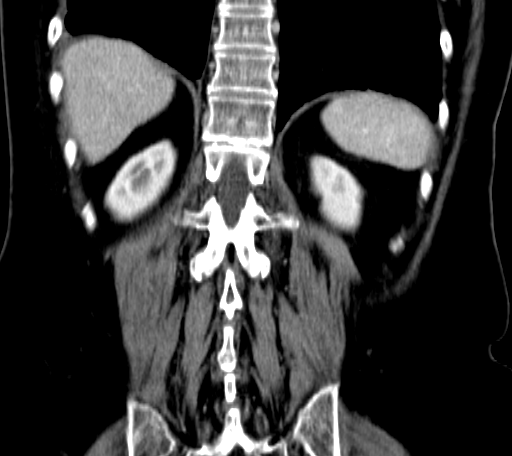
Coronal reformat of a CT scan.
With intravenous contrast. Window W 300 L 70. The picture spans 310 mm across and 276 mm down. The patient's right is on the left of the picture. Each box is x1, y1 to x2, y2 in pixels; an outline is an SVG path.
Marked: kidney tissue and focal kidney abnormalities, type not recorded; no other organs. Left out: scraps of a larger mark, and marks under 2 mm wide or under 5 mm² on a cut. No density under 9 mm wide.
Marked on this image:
Right kidney tissue: x1=106 y1=137 x2=177 y2=219. Left kidney x1=310 y1=155 x2=363 y2=229.
No focal abnormality is marked in either kidney on this image.